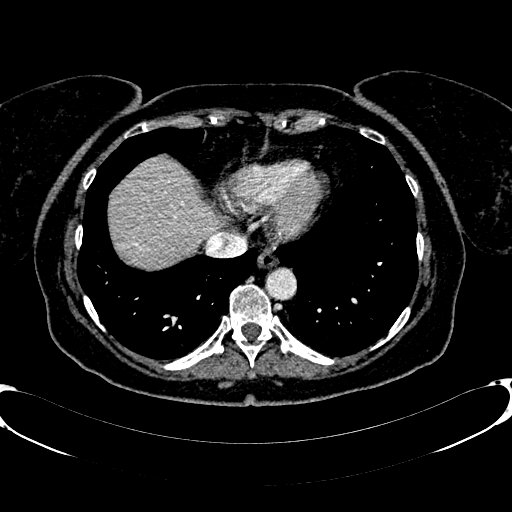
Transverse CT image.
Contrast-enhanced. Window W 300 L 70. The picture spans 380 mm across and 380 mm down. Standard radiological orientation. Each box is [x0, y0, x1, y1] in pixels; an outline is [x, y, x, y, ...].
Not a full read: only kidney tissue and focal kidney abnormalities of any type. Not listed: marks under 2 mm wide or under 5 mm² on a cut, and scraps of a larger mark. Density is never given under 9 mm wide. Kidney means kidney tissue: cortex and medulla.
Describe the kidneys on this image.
This slice is roughly 7 cm above the level of the kidney and shows no kidney.